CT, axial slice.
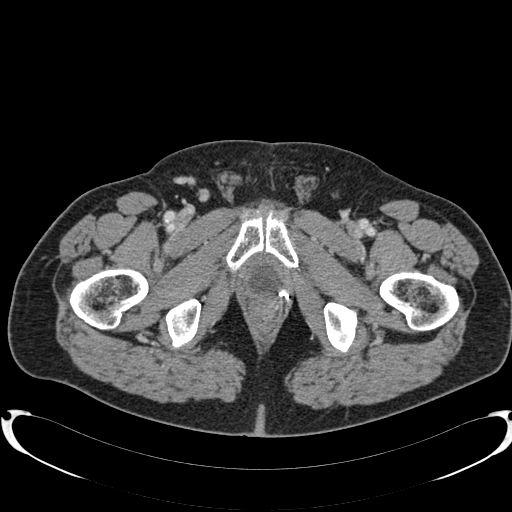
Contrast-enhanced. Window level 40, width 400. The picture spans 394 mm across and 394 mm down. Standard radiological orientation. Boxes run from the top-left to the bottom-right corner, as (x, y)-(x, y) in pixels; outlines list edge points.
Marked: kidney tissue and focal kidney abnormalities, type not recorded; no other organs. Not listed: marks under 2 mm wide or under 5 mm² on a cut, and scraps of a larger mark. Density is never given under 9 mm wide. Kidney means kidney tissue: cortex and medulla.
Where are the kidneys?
The slice lies below the level of the kidneys, by roughly 21 cm; no kidney tissue is cut.
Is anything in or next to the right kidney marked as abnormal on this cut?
No.
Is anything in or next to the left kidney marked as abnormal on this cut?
No.